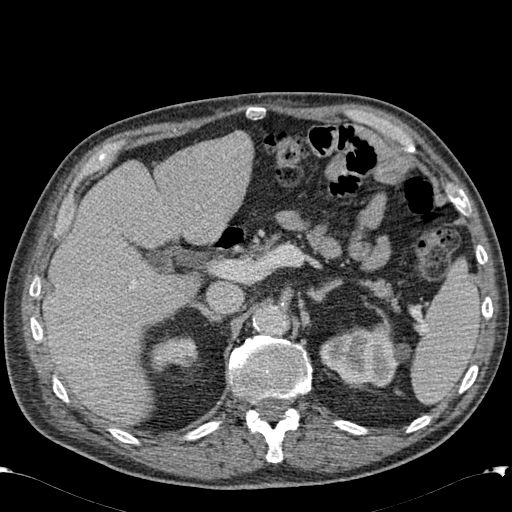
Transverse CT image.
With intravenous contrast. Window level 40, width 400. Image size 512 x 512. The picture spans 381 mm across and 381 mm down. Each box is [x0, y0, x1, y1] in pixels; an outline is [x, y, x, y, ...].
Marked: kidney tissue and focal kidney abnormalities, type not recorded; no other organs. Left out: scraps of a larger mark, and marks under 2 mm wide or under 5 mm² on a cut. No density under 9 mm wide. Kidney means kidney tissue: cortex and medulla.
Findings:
The right renal parenchyma is at [148, 336, 200, 374], cut through its upper pole. Left kidney tissue: outline [378, 328, 385, 329, 387, 335, 392, 340, 393, 343, 397, 345, 395, 349, 395, 355, 399, 360, 403, 361, 397, 367, 392, 381, 387, 385, 376, 386, 369, 382, 358, 385, 348, 385, 334, 370, 322, 362, 320, 356, 321, 348, 327, 341, 332, 338, 339, 335, 349, 334, 357, 330, 371, 330], cut through its upper pole.
Lesion of the left kidney, lateral part, 13 x 11 mm, at [394, 342, 411, 362]; average density 15 HU, near water density, darker than the nearby kidney tissue (about 110 HU).
No lesion is recorded in the right kidney on this cut.